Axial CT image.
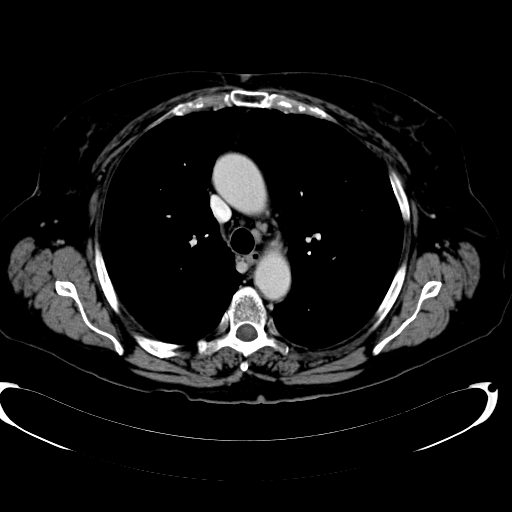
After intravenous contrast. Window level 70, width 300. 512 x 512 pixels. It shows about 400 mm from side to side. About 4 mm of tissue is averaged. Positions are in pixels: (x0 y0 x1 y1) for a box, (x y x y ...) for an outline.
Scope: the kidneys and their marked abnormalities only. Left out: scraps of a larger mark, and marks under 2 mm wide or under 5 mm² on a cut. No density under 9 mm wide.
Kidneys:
This slice is roughly 21 cm above the level of the kidneys and shows no kidney.